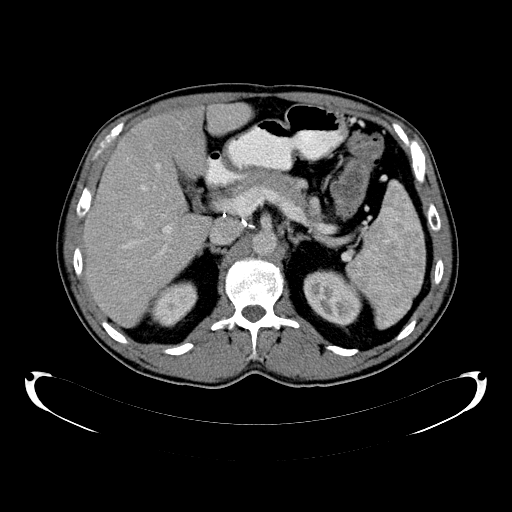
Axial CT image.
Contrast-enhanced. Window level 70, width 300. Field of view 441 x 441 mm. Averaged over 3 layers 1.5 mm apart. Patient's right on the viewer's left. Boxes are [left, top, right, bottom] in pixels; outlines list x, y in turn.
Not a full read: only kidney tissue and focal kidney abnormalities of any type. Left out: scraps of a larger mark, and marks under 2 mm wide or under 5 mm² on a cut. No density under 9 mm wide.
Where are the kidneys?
Right kidney tissue: outline [188, 282, 194, 284, 196, 287, 197, 300, 194, 307, 179, 322, 171, 325, 161, 324, 153, 320, 151, 316, 151, 310, 157, 298, 167, 288, 173, 286, 174, 284], cut through its upper third. Left kidney tissue: outline [318, 271, 332, 271, 340, 274, 344, 277, 349, 285, 358, 293, 361, 301, 361, 310, 358, 317, 353, 323, 345, 326, 331, 323, 328, 320, 319, 316, 310, 307, 307, 298, 304, 294, 303, 284, 305, 277, 313, 272]; the slice crosses its upper third.
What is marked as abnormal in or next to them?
The right kidney shows no marked lesion here.